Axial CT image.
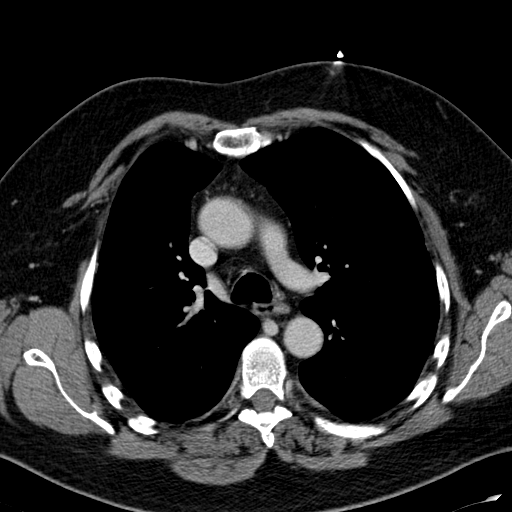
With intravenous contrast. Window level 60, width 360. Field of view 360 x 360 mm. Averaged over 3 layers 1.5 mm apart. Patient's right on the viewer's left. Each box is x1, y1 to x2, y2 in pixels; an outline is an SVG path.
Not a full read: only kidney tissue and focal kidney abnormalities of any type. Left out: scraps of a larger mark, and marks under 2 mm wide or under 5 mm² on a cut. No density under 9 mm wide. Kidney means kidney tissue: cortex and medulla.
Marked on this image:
The slice lies above the level of the kidneys, by roughly 17 cm; no kidney tissue is cut.